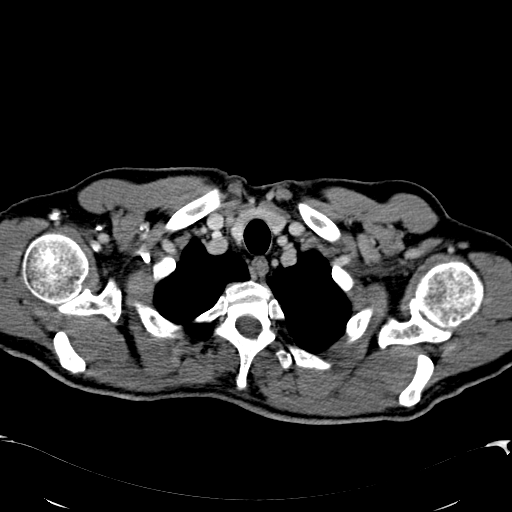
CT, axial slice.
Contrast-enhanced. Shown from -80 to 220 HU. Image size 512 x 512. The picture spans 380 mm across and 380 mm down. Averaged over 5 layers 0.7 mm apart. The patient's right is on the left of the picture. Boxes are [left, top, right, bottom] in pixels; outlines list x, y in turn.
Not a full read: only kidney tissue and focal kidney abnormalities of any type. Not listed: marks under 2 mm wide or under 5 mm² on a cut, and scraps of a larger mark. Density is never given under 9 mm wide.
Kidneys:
The slice lies above the level of the kidneys, by roughly 24 cm; no kidney tissue is cut.